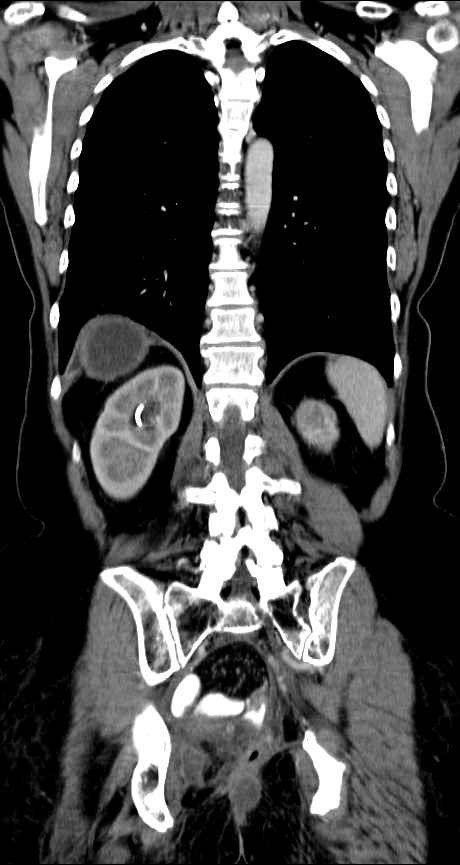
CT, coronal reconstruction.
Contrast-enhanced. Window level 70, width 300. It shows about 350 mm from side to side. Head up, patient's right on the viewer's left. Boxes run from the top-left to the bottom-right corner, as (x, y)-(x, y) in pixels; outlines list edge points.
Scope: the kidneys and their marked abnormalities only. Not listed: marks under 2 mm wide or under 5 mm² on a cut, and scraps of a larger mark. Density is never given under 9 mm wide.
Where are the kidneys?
The right renal parenchyma is at (89, 363)-(186, 500). Left kidney (294, 398)-(340, 450).
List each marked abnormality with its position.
No focal abnormality is recorded in either kidney on this cut.